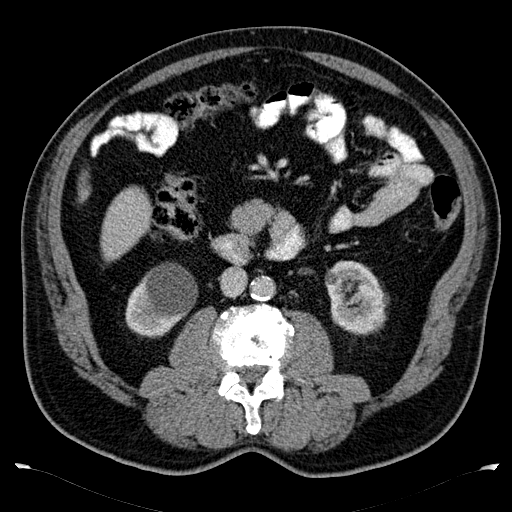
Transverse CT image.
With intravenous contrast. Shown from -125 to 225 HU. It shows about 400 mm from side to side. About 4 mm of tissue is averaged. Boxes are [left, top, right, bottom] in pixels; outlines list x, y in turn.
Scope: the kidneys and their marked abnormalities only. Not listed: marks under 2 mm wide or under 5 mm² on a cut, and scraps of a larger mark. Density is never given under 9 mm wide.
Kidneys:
Right kidney tissue: outline [147, 272, 149, 273, 146, 281, 146, 285, 150, 302, 154, 311, 158, 314, 165, 316, 187, 312, 185, 316, 178, 320, 168, 331, 156, 337, 149, 337, 134, 331, 129, 326, 128, 321, 126, 319, 128, 300, 137, 288, 140, 280], at the level of its lower pole. Left kidney tissue: outline [340, 261, 358, 262, 359, 264, 365, 266, 378, 280, 385, 293, 383, 301, 386, 304, 386, 319, 377, 328, 365, 335, 358, 335, 341, 328, 332, 318, 332, 301, 330, 299, 326, 285, 334, 285, 338, 281, 337, 274, 331, 270].
Focal abnormality of the right kidney, anteromedial part, 44 x 41 mm, outline [172, 261, 181, 265, 194, 278, 198, 286, 198, 299, 196, 305, 190, 311, 181, 314, 164, 316, 154, 312, 150, 303, 146, 280, 148, 274, 153, 268, 165, 262]; attenuation near 10 HU, near water density, lower than the kidney tissue beside it (about 80 HU).
12 x 11 mm focal abnormality of the left kidney, anteromedial part, at [324, 270, 339, 287]; average density 25 HU, lower than the kidney tissue beside it (about 85 HU).
Focal abnormality of the left kidney, lateral part, 7 x 5 mm, at [382, 294, 391, 305].